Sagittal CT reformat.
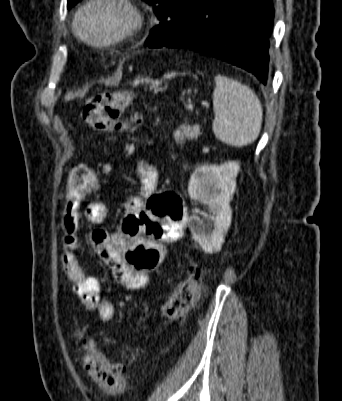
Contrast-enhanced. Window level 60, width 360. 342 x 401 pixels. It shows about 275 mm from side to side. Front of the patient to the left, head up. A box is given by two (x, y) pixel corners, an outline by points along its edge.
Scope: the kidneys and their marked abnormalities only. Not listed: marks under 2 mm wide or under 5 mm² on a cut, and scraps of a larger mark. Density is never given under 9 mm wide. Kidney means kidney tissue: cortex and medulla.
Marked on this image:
Left kidney tissue: outline (228, 160) (235, 160) (240, 166) (239, 175) (236, 178) (235, 194) (231, 202) (231, 224) (226, 233) (223, 234) (225, 235) (225, 239) (223, 246) (219, 252) (216, 254) (207, 254) (200, 248) (199, 245) (193, 239) (193, 234) (199, 235) (202, 232) (202, 227) (195, 218) (190, 220) (190, 214) (205, 214) (204, 214) (201, 217) (201, 218) (204, 220) (205, 225) (207, 227) (208, 218) (206, 216) (208, 213) (208, 210) (203, 205) (195, 205) (191, 201) (188, 190) (189, 181) (195, 168) (201, 164) (224, 164).
The left kidney has a focal lesion of 1.4 x 1.0 cm, anterior lower pole, at (187, 217)-(203, 236); attenuation near 15 HU, near water density, darker than the nearby kidney tissue (about 50 HU). 0.9 x 0.6 cm focal lesion of the left kidney, anterior part, at (194, 170)-(207, 180). Left renal focal lesion, at (216, 188)-(222, 193); smaller than 5 mm in this plane. Left renal focal lesion, at (221, 232)-(228, 236); only its edge is cut here.